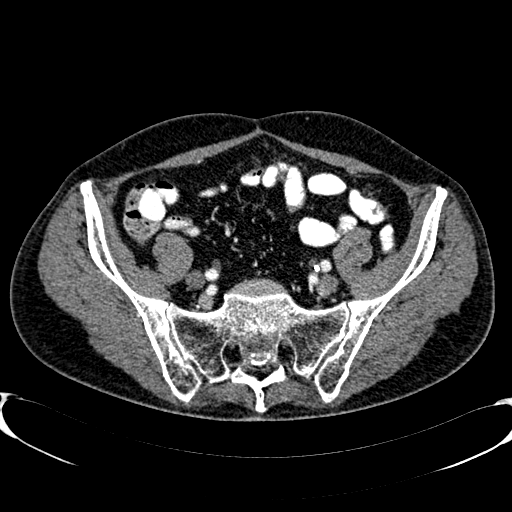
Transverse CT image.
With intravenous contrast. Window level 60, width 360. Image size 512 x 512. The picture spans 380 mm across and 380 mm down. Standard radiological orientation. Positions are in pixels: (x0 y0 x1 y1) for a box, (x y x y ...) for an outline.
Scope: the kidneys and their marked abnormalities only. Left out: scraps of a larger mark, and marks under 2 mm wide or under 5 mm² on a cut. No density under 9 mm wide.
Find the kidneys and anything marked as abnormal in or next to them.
The slice lies below the level of the kidneys, by about 11 cm; no kidney tissue is cut.